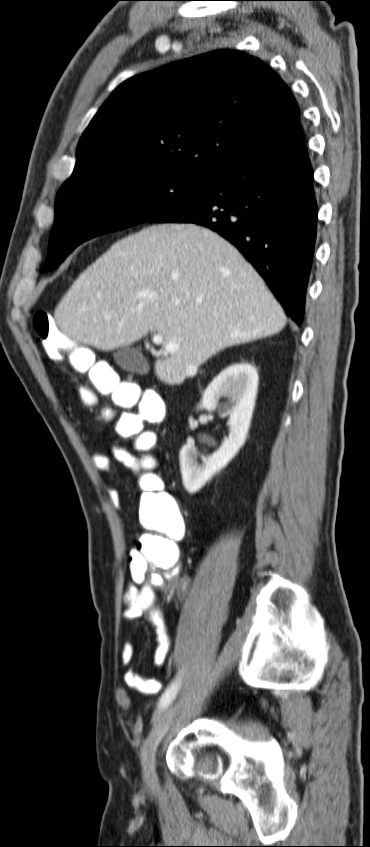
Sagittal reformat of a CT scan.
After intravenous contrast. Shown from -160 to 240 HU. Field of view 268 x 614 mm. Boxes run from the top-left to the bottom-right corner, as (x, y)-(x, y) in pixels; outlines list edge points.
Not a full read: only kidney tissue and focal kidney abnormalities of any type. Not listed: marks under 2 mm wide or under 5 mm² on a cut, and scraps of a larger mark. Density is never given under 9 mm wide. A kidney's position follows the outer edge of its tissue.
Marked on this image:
Right kidney (178, 358)-(259, 495).
No focal lesion is recorded in the right kidney on this cut.